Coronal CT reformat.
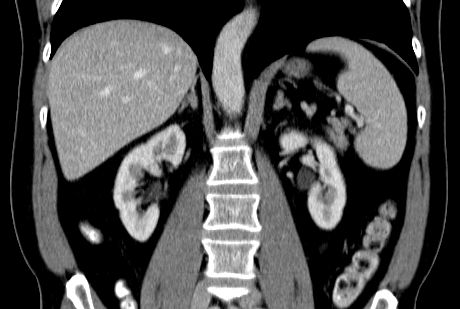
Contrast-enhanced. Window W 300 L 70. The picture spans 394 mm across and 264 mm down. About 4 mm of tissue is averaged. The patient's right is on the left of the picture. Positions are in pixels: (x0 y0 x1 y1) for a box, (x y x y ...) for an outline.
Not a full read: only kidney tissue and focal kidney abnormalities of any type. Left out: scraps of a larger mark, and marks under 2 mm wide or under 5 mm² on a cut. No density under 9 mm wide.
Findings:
Right kidney tissue: (112 124 188 243). Left kidney tissue: in two parts, outline (287 132 303 133 306 137 304 147 297 148 292 152 284 152 281 142 283 139 283 134) and outline (320 140 323 140 329 146 337 158 339 172 342 176 346 192 346 202 344 208 336 226 331 231 327 231 316 224 308 208 308 199 310 197 310 192 313 190 314 187 321 186 323 184 323 177 321 175 320 166 318 163 318 155 314 146).
The left kidney shows no marked focal abnormality here.